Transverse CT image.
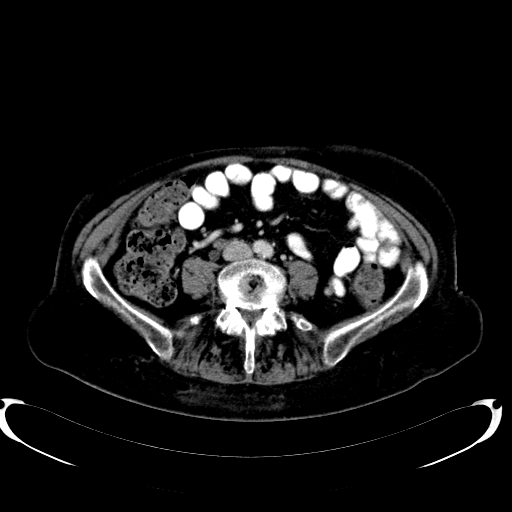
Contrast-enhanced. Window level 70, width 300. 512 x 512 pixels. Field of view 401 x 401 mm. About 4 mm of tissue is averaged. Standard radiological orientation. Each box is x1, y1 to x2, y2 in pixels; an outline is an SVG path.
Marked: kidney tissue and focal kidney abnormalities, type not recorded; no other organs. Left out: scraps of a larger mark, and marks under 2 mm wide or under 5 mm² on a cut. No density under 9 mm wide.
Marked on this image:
No kidney is on this slice, which lies less than 3 cm below the level of the kidneys.